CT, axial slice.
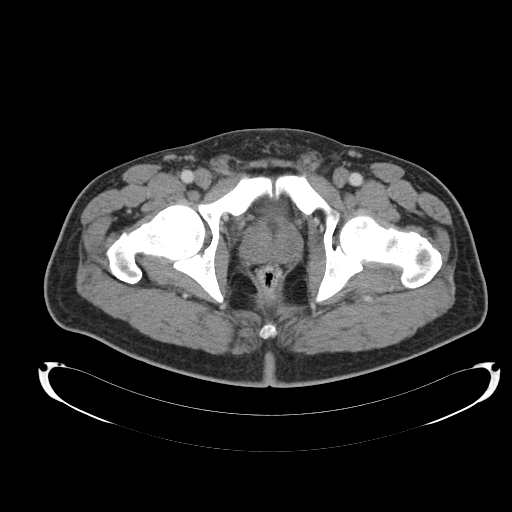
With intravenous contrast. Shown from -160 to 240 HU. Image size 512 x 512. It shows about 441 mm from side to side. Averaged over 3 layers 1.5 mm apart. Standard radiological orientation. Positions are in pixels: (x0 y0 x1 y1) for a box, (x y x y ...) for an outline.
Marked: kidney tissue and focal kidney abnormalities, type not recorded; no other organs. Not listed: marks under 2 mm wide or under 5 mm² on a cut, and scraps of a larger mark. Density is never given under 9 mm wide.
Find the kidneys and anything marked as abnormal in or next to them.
This slice is roughly 18 cm below the level of the kidneys and shows no kidney.